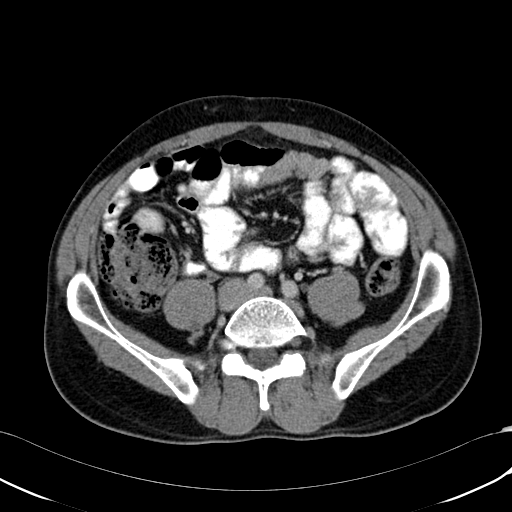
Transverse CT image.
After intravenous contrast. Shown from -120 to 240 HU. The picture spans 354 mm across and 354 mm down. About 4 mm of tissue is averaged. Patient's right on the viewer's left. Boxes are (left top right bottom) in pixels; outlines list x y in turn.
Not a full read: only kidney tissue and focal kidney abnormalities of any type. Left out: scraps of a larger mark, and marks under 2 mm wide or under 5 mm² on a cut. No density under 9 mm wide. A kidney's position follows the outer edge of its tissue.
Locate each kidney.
No kidney is on this slice, which lies about 4 cm below the level of the kidneys.
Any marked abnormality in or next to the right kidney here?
No.
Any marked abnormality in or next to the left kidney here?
No.